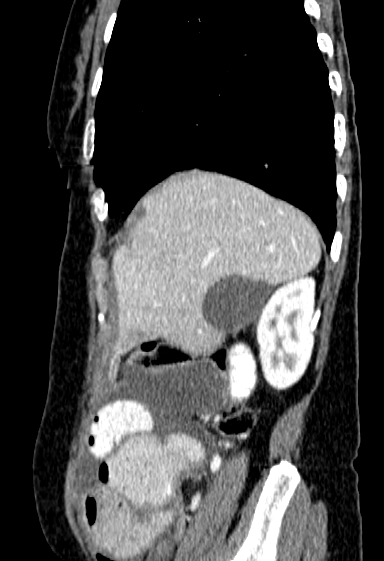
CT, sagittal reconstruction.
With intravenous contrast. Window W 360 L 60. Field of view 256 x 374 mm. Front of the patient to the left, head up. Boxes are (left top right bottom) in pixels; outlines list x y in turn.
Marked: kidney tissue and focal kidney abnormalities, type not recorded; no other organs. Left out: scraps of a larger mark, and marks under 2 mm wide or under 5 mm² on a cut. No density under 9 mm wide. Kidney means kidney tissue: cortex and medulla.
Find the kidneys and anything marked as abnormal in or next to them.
The right renal parenchyma is at (255 275 317 390).
No focal abnormality is marked in the right kidney on this image.